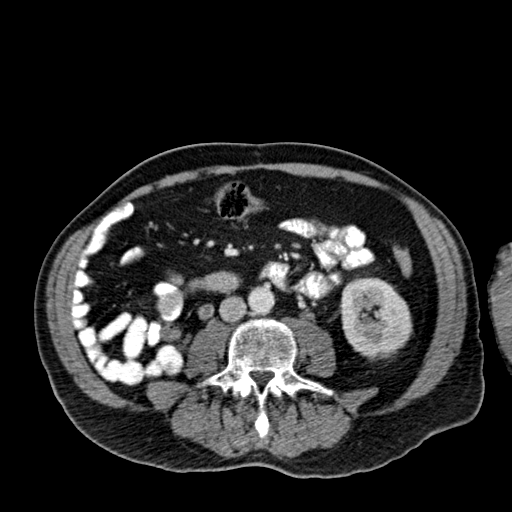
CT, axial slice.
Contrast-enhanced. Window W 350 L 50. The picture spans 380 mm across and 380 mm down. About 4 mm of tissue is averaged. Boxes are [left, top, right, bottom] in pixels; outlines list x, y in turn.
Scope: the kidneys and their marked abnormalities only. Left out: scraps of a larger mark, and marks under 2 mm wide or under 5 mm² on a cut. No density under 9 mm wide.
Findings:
The right kidney is not seen on this cut. The left renal parenchyma is at [340, 276, 414, 360]; the slice crosses its lower pole.
The left kidney shows no marked lesion here.